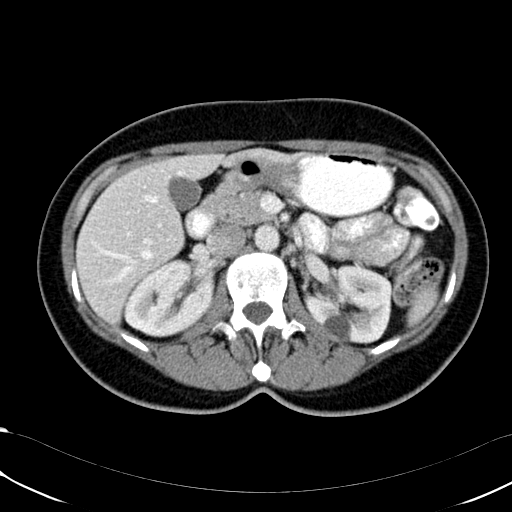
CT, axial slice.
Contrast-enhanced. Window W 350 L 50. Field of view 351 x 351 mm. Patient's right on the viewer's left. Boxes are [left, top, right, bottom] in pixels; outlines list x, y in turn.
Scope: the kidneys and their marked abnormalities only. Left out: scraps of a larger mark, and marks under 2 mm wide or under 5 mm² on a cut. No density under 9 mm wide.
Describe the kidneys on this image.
The right renal parenchyma is at [123, 259, 216, 339], at the level of its middle third. Left kidney tissue: in two parts, outline [307, 293, 310, 293, 314, 297, 319, 297, 326, 300, 329, 300, 333, 303, 335, 308, 341, 314, 334, 316, 328, 316, 324, 322, 320, 323, 311, 315, 311, 313, 305, 305, 305, 294] and outline [346, 266, 356, 266, 374, 271, 384, 277, 391, 285, 392, 296, 390, 304, 390, 316, 387, 329, 381, 338, 372, 343, 356, 343, 350, 341, 352, 328, 349, 321, 346, 317, 352, 313, 361, 313, 362, 308, 350, 303, 339, 284, 337, 271, 339, 268], cut through its middle third.
[{"finding": "focal lesion", "kidney": "left", "site": "posteromedial part", "size": "22 mm", "density": "about 10 HU inside, near water density", "location": "[322, 314, 353, 342]"}]
No focal abnormality is marked in the right kidney on this image.